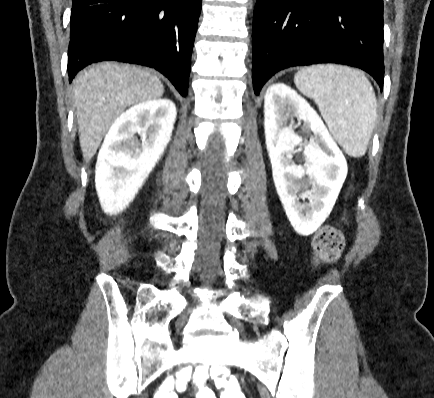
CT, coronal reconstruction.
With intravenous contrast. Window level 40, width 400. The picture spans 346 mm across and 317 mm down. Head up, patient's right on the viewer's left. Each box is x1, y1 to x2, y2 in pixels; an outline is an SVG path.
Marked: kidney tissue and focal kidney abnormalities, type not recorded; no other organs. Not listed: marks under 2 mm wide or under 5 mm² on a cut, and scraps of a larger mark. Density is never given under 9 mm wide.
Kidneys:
Right kidney x1=93 y1=97 x2=179 y2=218. Left kidney x1=262 y1=81 x2=350 y2=238.
No focal abnormality is recorded in either kidney on this cut.